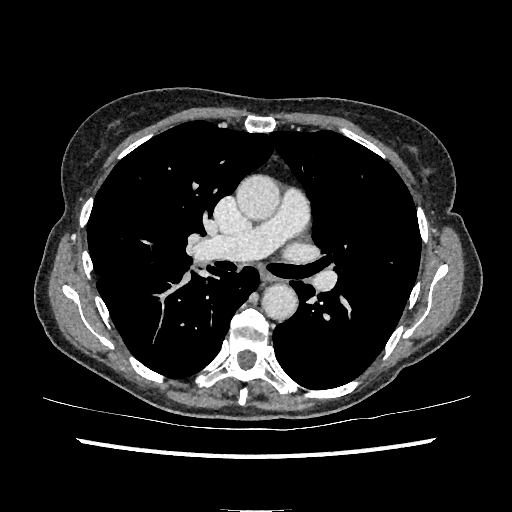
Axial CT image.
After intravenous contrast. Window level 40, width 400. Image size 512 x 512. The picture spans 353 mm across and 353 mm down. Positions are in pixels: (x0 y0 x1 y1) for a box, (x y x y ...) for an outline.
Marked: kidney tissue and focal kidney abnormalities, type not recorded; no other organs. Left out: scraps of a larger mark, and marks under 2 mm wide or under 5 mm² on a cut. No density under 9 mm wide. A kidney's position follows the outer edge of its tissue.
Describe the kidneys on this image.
No kidney is on this slice, which lies about 15 cm above the level of the kidneys.